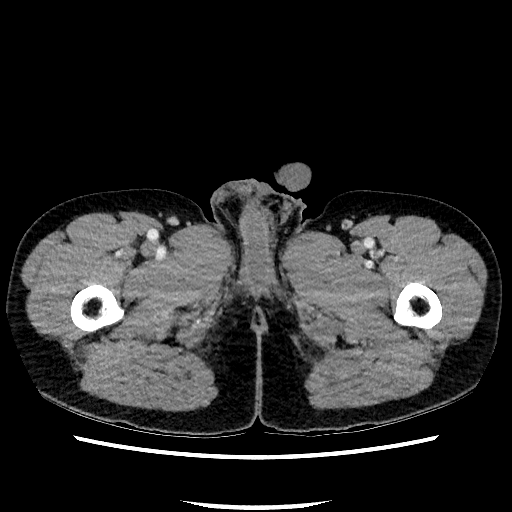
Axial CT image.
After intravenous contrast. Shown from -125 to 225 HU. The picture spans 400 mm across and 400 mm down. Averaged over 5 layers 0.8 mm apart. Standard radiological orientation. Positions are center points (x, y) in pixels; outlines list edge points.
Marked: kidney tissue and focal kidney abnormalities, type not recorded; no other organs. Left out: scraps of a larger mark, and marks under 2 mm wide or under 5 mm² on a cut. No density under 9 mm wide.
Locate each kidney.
No kidney is on this slice, which lies about 27 cm below the level of the kidneys.
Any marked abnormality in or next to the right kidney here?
No.
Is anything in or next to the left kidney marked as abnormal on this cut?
No.